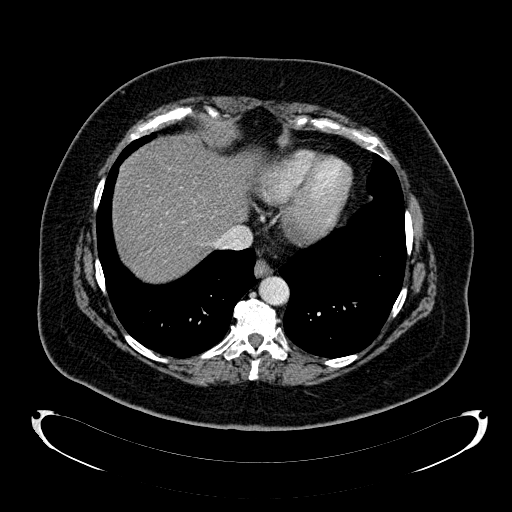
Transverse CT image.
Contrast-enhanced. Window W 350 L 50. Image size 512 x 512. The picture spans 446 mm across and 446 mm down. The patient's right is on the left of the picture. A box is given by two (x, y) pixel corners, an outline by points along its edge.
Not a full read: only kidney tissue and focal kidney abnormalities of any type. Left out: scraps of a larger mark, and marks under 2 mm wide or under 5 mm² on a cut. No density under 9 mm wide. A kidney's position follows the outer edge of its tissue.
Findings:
This slice is roughly 7 cm above the level of the kidneys and shows no kidney.